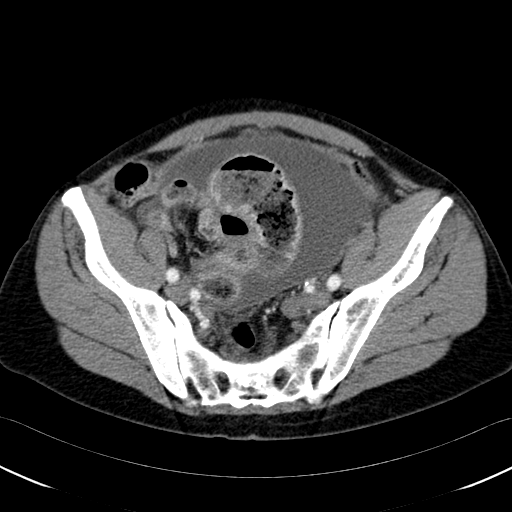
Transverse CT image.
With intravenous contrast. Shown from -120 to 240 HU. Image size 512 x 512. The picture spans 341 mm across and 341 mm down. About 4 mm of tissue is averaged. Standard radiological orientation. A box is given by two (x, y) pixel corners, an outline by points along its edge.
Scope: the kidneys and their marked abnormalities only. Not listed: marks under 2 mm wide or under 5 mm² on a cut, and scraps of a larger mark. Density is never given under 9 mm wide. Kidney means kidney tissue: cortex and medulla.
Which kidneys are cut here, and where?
The slice lies below the level of the kidneys, by about 12 cm; no kidney tissue is cut.
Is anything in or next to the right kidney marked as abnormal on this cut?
No.
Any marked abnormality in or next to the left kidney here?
No.